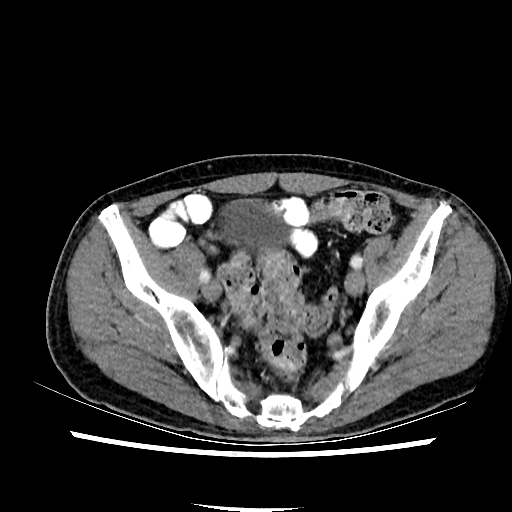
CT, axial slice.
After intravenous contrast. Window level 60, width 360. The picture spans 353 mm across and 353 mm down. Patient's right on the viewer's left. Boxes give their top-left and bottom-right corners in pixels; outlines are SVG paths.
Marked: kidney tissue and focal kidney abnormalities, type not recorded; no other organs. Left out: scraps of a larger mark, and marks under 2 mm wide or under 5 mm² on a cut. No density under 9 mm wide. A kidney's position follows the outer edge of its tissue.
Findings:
The slice lies below the level of the kidneys, by about 12 cm; no kidney tissue is cut.